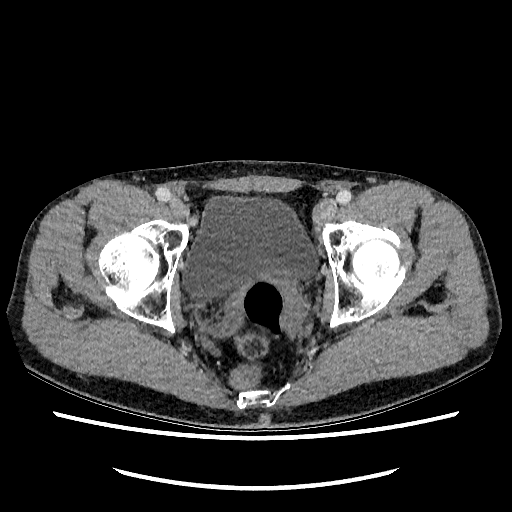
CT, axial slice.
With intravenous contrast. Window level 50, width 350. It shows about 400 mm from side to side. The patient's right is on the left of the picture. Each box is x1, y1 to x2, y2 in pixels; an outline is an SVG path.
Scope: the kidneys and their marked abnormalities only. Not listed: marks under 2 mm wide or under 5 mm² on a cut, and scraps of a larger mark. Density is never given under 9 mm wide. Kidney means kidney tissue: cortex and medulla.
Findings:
No kidney is on this slice, which lies about 18 cm below the level of the kidneys.